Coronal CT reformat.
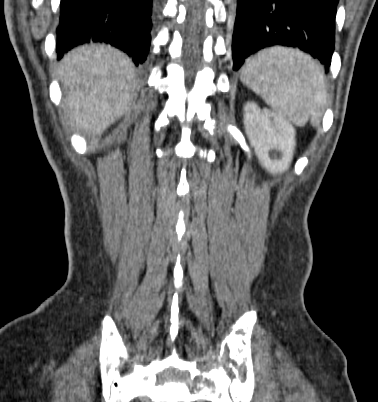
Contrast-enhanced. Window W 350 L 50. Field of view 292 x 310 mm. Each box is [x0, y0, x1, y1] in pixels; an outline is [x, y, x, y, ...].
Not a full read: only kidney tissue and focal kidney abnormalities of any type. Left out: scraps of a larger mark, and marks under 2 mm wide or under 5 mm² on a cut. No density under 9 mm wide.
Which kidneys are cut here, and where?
No right kidney on this image. Left kidney tissue: outline [251, 107, 256, 107, 264, 111, 270, 111, 277, 115, 281, 115, 290, 122, 295, 129, 296, 136, 294, 138, 296, 140, 296, 144, 293, 147, 291, 163, 284, 171, 273, 171, 269, 169, 264, 163, 261, 163, 257, 153, 253, 151, 248, 139, 246, 138, 246, 111, 248, 111].
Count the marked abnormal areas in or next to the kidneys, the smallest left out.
One.
The left kidney has a lesion of 11 x 9 mm, at [268, 148, 283, 161]; mean about 10 HU, close to water in density.